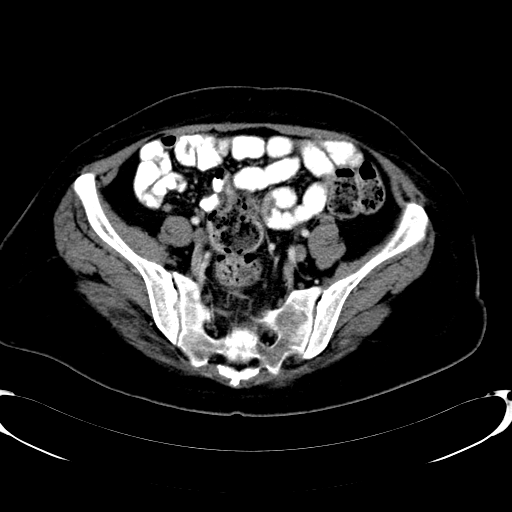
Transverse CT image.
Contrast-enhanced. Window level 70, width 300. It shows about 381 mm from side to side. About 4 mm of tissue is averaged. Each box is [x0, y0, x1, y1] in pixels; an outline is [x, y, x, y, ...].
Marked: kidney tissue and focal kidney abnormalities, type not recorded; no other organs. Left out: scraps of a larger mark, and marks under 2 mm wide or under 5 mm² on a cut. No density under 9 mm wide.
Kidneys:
The slice lies below the level of the kidneys, by about 8 cm; no kidney tissue is cut.